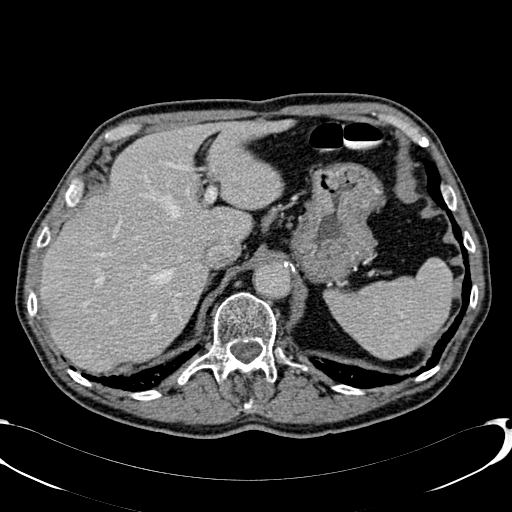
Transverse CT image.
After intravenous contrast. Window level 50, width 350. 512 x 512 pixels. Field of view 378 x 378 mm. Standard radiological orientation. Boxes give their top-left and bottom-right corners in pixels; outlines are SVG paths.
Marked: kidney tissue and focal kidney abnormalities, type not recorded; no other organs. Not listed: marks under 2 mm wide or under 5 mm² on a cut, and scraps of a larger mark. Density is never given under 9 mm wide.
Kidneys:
No kidney is on this slice, which lies less than 3 cm above the level of the kidneys.